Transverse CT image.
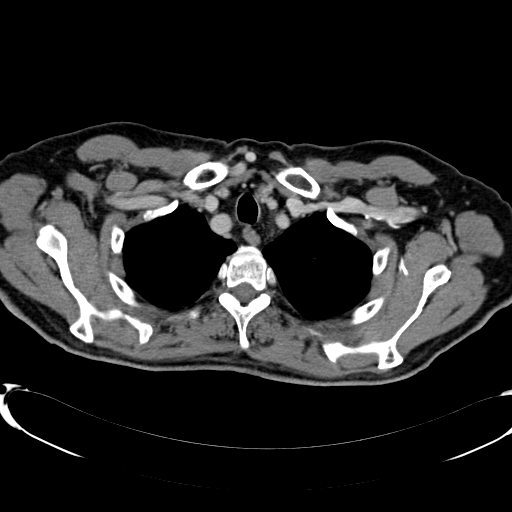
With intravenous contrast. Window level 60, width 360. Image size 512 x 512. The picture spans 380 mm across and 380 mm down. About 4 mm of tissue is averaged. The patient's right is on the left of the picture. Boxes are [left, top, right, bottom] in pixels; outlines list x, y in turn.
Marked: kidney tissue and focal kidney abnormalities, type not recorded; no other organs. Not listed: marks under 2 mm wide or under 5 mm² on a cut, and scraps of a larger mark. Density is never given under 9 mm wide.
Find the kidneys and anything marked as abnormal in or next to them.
No kidney is on this slice, which lies roughly 29 cm above the level of the kidney.